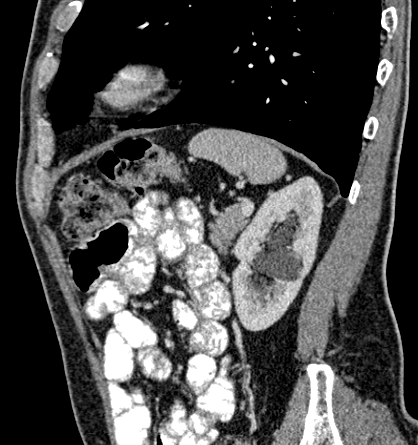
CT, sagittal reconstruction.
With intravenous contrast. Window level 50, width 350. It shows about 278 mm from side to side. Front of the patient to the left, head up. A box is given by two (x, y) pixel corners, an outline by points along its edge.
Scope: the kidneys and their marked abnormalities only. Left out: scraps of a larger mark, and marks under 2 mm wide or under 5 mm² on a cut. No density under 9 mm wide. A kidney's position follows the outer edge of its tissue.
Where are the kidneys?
Left kidney (230, 174)-(325, 334).
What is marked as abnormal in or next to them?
- Abnormality of the left kidney, at point (282, 273); drawn on only a few slices.